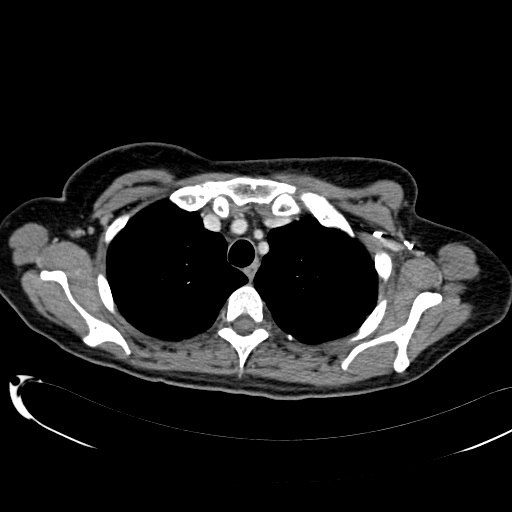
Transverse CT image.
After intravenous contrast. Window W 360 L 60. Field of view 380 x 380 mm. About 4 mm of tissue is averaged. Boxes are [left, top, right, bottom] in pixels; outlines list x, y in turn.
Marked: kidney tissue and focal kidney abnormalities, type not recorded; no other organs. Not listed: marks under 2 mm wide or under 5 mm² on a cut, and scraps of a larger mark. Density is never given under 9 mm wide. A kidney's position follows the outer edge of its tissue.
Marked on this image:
This slice is about 21 cm above the level of the kidneys and shows no kidney.